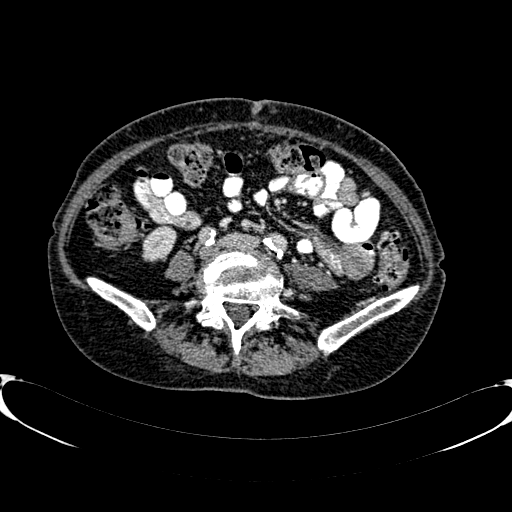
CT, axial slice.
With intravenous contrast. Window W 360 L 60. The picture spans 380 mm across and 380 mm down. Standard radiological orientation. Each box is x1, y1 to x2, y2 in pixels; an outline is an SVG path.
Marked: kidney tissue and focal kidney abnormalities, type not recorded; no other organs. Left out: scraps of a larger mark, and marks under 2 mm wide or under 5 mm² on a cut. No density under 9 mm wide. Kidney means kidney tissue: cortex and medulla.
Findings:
Right kidney tissue: outline M160 226H168L169 228L174 229L177 232V241L175 242L174 248L172 249L170 255H168L166 259L159 261H147L143 257L144 240L146 239V237L152 230L159 228Z, at the level of its lower third. The left kidney is not seen on this cut.
The right kidney shows no marked abnormality here.